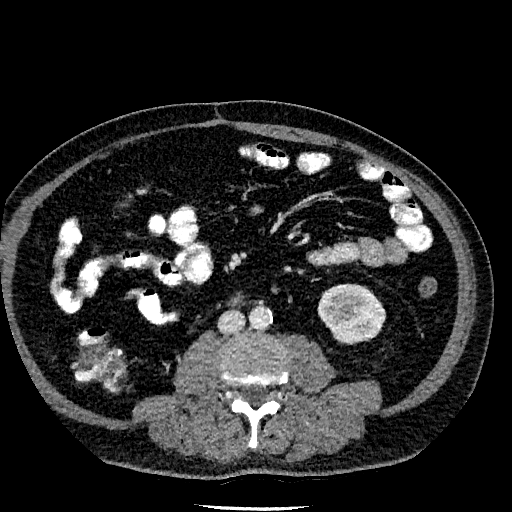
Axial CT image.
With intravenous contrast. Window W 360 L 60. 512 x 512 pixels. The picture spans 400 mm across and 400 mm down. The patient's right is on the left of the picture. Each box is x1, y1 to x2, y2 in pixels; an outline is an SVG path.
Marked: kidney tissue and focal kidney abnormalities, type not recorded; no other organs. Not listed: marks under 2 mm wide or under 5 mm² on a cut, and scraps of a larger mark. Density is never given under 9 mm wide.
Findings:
The right kidney is not seen on this cut. Left kidney tissue: outline M345 284L363 286L361 287L368 290L366 292L373 295L380 303L384 313V320L378 330L371 337L352 342L343 341L333 334L324 318L323 316L322 318L320 317L319 305L322 297L335 287Z, at the level of its lower third.
The left kidney shows no marked lesion here.